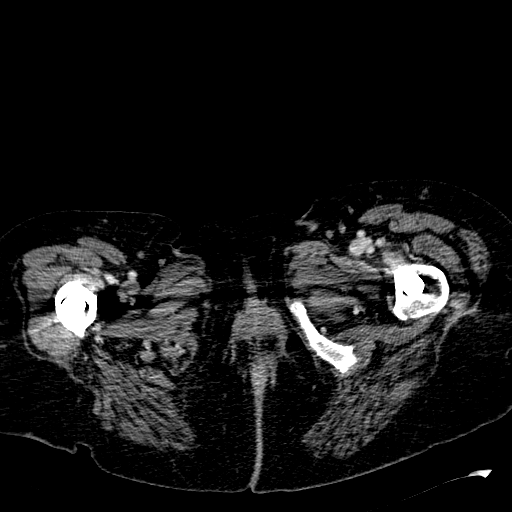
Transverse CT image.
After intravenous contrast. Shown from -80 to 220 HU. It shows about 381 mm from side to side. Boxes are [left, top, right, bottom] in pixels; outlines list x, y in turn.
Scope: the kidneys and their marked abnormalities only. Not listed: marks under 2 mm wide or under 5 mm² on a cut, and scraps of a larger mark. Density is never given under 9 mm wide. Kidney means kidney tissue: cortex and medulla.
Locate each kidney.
This slice is roughly 21 cm below the level of the kidneys and shows no kidney.
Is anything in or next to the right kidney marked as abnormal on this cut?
No.
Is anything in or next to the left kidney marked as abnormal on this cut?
No.